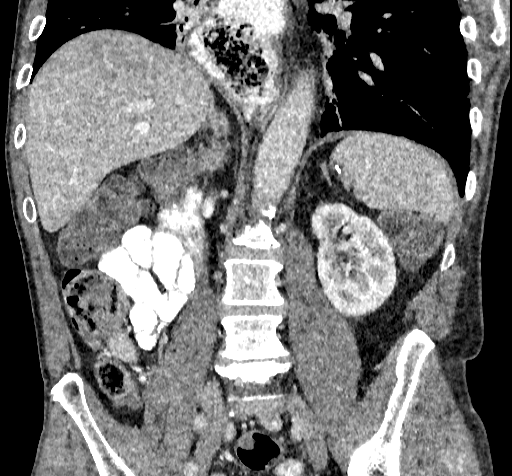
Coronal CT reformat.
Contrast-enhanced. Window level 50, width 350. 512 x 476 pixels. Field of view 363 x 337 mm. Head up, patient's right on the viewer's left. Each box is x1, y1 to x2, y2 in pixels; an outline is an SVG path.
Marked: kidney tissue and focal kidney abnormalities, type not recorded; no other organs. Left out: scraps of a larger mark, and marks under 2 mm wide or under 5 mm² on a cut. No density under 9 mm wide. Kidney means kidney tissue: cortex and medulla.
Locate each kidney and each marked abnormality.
The right kidney is not seen on this cut. Left kidney tissue: x1=310 y1=201 x2=398 y2=318.
No abnormality is recorded in the left kidney on this cut.